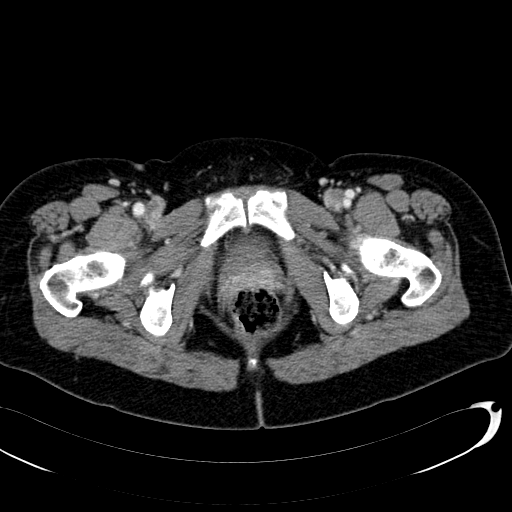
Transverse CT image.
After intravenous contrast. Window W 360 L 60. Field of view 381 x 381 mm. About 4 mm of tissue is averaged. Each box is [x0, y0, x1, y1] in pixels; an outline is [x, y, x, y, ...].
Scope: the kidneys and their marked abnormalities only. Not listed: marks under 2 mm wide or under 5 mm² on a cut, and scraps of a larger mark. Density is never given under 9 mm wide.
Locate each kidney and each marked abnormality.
No kidney is on this slice, which lies roughly 17 cm below the level of the kidneys.